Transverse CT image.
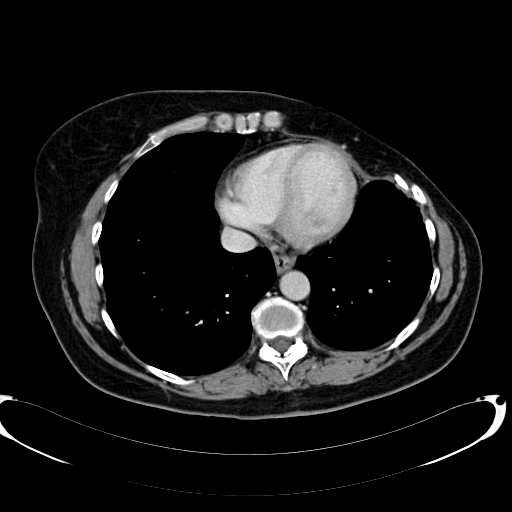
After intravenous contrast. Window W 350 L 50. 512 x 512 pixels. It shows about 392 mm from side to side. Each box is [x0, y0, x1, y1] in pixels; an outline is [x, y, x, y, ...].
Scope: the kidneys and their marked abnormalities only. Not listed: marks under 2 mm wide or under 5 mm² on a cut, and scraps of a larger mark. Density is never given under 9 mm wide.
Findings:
This slice is about 6 cm above the level of the kidneys and shows no kidney.